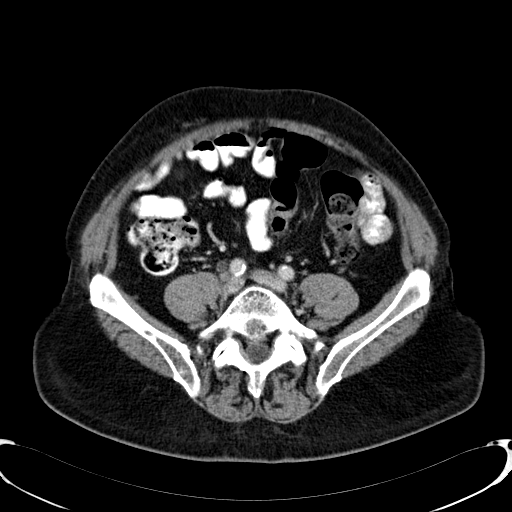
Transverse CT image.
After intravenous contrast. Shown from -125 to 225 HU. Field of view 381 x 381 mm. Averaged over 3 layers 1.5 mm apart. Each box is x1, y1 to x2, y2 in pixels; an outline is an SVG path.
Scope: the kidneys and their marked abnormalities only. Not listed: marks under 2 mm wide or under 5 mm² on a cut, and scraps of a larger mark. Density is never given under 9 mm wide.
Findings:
The slice lies below the level of the kidneys, by about 6 cm; no kidney tissue is cut.